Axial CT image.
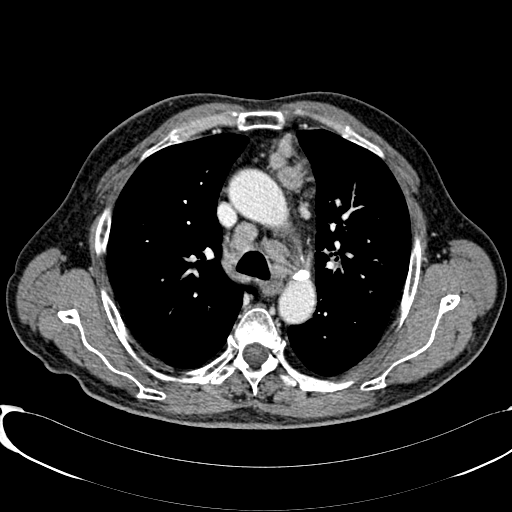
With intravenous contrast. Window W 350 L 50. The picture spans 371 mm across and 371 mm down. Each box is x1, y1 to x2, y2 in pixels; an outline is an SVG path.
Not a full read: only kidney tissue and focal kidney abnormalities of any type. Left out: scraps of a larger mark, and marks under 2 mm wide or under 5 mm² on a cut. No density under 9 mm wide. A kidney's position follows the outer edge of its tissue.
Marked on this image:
No kidney is on this slice, which lies roughly 17 cm above the level of the kidneys.